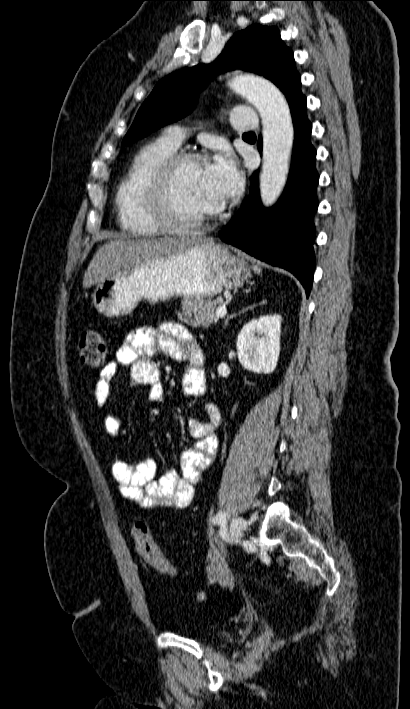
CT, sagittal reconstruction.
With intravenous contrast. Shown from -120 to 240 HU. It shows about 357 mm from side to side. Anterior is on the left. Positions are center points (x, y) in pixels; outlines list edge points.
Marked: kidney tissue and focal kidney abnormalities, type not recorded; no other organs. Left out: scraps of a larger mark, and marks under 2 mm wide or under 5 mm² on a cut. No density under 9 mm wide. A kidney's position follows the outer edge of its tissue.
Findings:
Left kidney tissue: outline (272, 313) (281, 316) (280, 353) (278, 363) (275, 369) (269, 374) (256, 374) (254, 372) (246, 370) (237, 358) (237, 336) (240, 333) (243, 326) (252, 319) (257, 319) (262, 315) (270, 315).